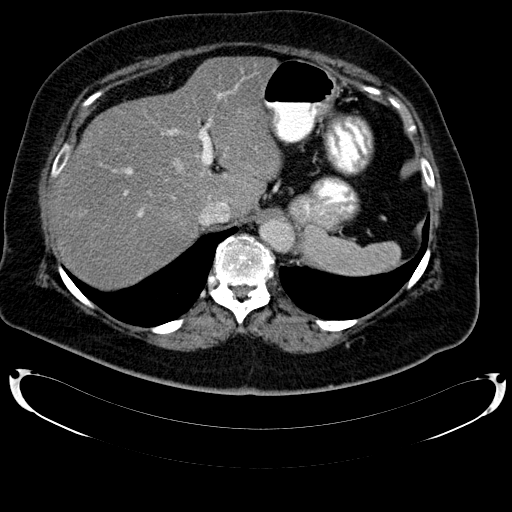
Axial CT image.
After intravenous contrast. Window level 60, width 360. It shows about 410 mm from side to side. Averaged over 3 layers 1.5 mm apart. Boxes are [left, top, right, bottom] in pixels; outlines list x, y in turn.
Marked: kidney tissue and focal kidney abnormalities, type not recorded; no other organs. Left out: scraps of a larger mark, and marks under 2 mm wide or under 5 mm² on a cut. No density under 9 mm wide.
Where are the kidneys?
The slice lies above the level of the kidney, by about 6 cm; no kidney tissue is cut.
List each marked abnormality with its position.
None.